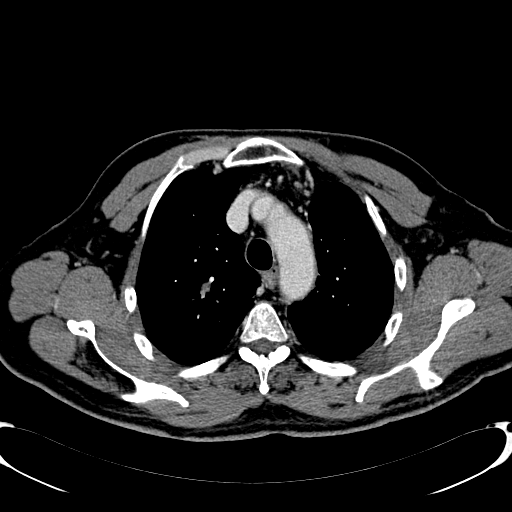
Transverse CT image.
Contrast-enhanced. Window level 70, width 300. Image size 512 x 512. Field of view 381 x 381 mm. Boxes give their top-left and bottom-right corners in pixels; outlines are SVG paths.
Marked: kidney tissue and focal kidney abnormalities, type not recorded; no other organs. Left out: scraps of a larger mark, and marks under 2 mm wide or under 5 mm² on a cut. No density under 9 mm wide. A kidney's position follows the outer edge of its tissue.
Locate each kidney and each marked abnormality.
No kidney is on this slice, which lies roughly 22 cm above the level of the kidneys.